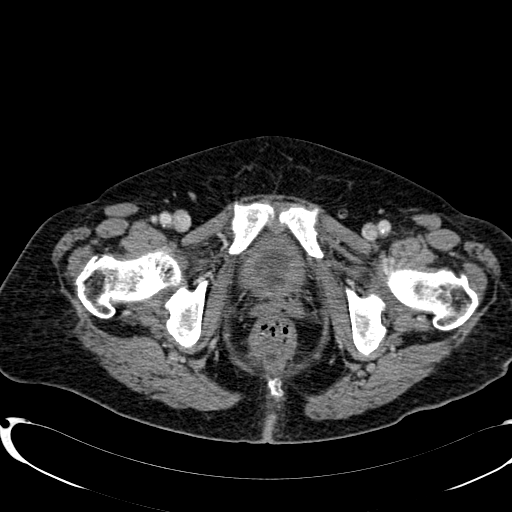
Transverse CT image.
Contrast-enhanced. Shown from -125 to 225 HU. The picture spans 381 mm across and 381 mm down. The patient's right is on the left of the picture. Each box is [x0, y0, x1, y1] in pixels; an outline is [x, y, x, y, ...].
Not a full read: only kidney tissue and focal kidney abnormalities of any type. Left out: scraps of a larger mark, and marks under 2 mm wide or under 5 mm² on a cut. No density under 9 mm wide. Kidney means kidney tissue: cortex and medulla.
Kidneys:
No kidney is on this slice, which lies about 17 cm below the level of the kidneys.